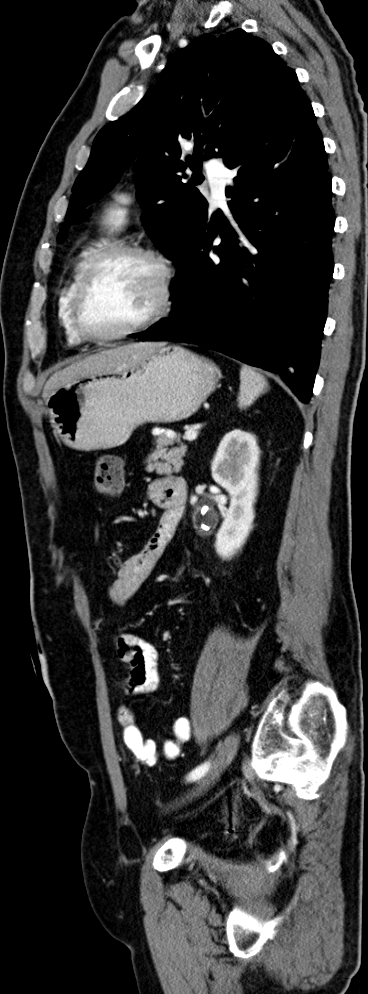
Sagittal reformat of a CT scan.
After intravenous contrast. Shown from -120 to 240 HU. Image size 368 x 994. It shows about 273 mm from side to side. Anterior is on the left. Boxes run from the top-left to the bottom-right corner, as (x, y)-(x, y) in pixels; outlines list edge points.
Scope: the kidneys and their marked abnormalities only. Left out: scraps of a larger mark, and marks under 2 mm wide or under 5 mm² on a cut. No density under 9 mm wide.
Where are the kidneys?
Left kidney tissue: (209, 426)-(263, 561).
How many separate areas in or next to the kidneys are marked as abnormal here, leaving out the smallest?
None.
No focal lesion is recorded in the left kidney on this cut.